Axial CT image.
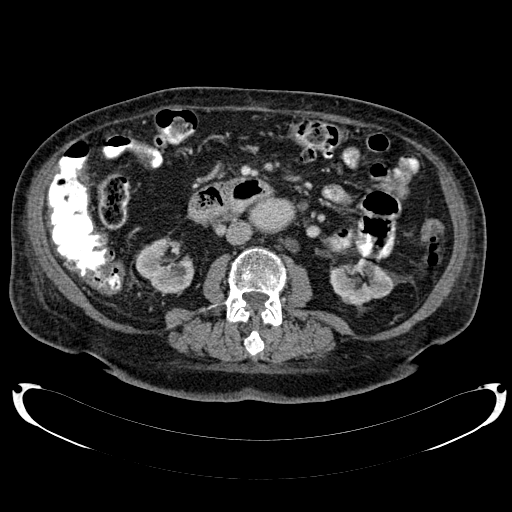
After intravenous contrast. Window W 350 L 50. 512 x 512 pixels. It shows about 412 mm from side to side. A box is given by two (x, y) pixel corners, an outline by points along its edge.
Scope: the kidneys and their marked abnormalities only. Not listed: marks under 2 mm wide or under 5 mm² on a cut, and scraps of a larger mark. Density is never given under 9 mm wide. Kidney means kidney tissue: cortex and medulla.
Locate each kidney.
Right kidney tissue: outline (162, 239) (165, 239) (168, 243) (171, 243) (168, 250) (164, 253) (162, 260) (160, 261) (164, 266) (167, 267) (171, 263) (177, 262) (184, 257) (189, 257) (193, 262) (194, 275) (191, 279) (190, 285) (179, 293) (163, 293) (157, 290) (153, 286) (152, 282) (140, 275) (137, 270) (137, 260) (140, 252) (145, 247) (151, 245) (153, 242). Left kidney tissue: in two parts, outline (375, 266) (383, 270) (385, 274) (388, 275) (393, 282) (393, 290) (390, 292) (388, 296) (383, 298) (373, 298) (373, 296) (372, 295) (372, 299) (369, 302) (364, 303) (362, 306) (355, 306) (354, 304) (344, 302) (343, 299) (333, 290) (331, 283) (331, 273) (336, 268) (341, 267) (353, 278) (353, 281) (356, 286) (358, 288) (360, 288) (364, 283) (367, 283) (369, 281) (369, 278) (367, 275) (375, 268) and (350, 258)-(368, 275); the slice crosses its lower pole.
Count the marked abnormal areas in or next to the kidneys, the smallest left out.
Three.
7 mm focal lesion of the right kidney, anterior part, at (163, 235)-(172, 244).
10 mm focal lesion of the right kidney, medial part, at (174, 266)-(188, 276).
11 mm focal lesion of the left kidney, anterior part, at (362, 260)-(376, 276); attenuation near 30 HU, lower than the kidney tissue beside it (about 90 HU).